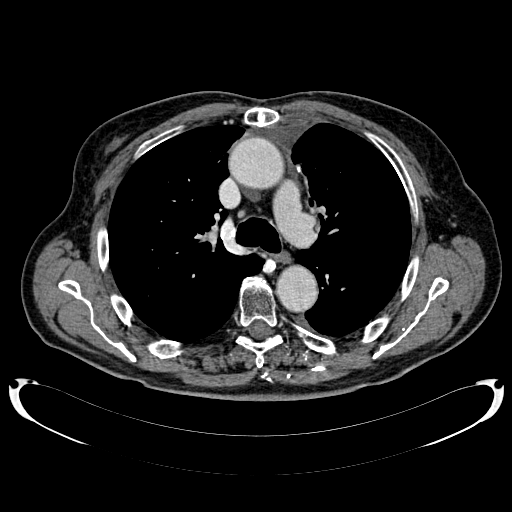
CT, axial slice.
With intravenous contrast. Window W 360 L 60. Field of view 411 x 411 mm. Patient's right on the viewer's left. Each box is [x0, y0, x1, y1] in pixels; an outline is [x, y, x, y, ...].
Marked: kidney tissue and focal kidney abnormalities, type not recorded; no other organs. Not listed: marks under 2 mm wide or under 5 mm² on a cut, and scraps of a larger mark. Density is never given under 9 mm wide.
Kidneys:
This slice is about 18 cm above the level of the kidneys and shows no kidney.